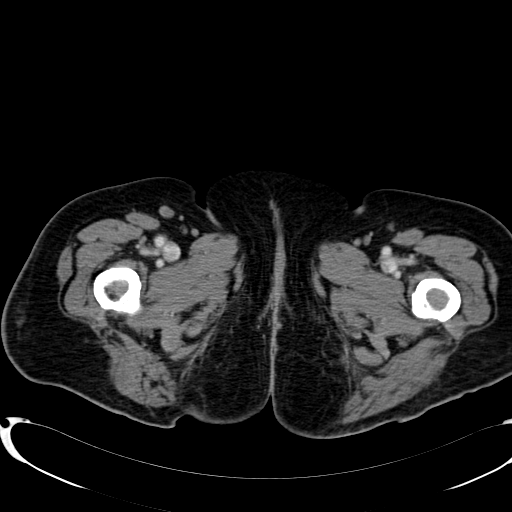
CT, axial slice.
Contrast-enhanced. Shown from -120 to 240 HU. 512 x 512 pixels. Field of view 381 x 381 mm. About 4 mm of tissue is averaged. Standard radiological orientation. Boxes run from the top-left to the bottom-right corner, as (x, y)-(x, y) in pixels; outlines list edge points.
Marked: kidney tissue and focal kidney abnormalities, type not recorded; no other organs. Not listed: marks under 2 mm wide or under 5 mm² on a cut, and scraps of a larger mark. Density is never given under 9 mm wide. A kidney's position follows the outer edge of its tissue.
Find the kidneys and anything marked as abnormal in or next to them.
No kidney is on this slice, which lies roughly 23 cm below the level of the kidneys.